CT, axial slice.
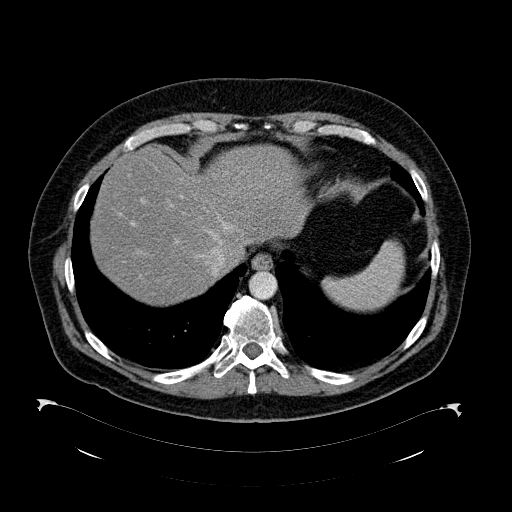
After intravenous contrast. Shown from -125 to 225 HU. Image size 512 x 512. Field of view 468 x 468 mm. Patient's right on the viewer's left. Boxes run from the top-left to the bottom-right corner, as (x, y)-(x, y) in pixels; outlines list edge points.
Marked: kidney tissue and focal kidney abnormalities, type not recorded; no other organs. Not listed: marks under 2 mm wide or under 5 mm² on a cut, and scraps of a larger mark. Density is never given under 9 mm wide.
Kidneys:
This slice is about 5 cm above the level of the kidneys and shows no kidney.